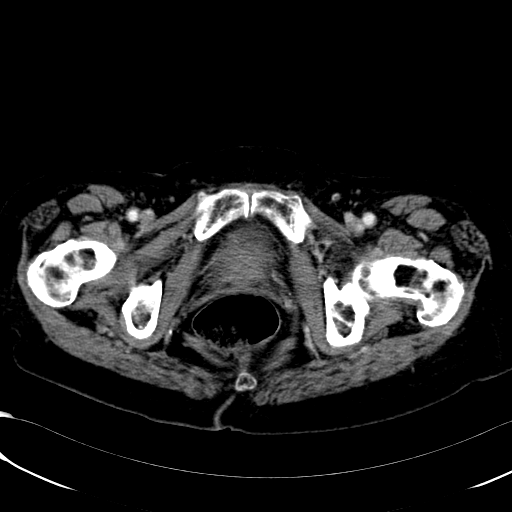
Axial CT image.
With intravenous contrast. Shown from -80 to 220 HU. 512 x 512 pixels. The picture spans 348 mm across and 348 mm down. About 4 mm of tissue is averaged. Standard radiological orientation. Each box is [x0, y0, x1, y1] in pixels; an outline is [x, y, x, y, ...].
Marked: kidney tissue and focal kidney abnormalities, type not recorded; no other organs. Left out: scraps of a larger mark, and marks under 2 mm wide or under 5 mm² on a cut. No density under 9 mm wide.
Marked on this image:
The slice lies below the level of the kidneys, by roughly 18 cm; no kidney tissue is cut.